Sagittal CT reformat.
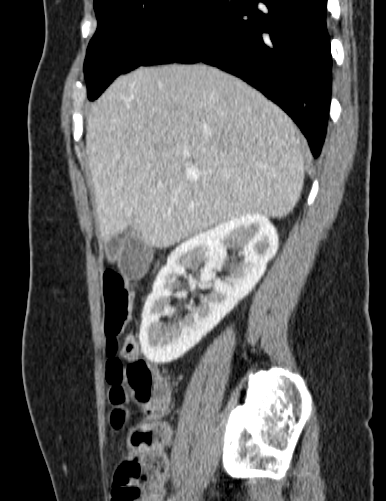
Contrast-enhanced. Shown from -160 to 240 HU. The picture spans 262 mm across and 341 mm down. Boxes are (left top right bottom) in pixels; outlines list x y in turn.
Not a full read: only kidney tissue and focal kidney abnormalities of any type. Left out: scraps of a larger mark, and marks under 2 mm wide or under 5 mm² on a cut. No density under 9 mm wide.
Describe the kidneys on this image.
Right kidney tissue: (137 212 281 366).
No focal abnormality is marked in the right kidney on this image.